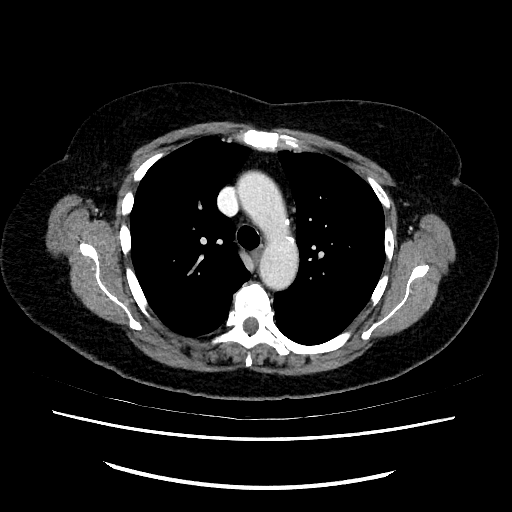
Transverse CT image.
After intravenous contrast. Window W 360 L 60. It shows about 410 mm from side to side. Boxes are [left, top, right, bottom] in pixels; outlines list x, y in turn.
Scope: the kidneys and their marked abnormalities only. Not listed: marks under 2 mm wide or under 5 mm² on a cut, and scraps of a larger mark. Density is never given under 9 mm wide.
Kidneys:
This slice is about 17 cm above the level of the kidneys and shows no kidney.